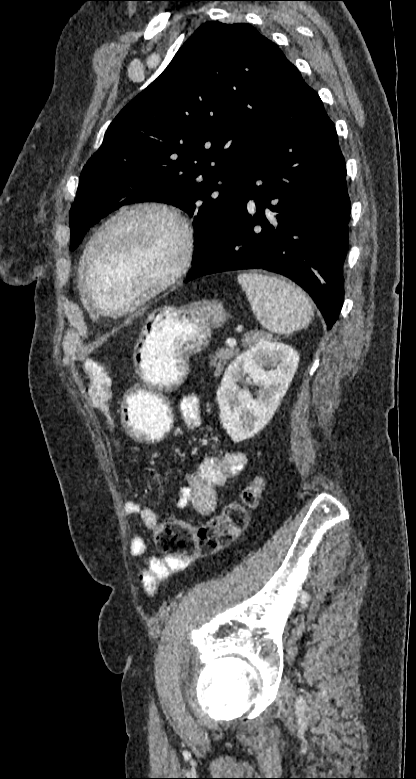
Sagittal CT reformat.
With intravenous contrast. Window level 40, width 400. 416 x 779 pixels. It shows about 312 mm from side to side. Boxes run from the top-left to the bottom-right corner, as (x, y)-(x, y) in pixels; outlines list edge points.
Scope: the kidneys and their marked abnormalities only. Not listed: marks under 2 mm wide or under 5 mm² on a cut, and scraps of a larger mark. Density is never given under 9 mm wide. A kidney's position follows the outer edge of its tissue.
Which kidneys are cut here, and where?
Left kidney (214, 340)-(302, 443).
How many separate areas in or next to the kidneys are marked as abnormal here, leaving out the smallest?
None.
No focal abnormality is marked in the left kidney on this image.